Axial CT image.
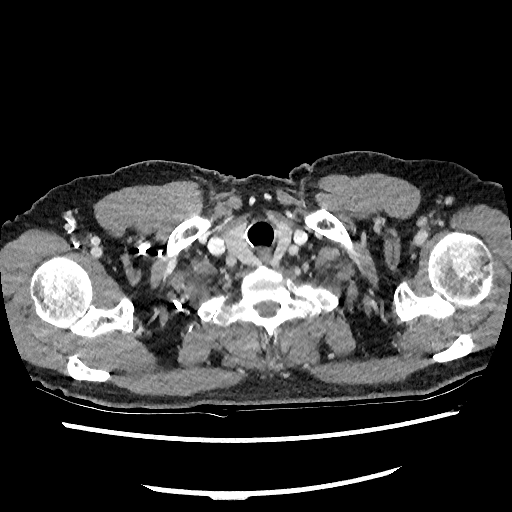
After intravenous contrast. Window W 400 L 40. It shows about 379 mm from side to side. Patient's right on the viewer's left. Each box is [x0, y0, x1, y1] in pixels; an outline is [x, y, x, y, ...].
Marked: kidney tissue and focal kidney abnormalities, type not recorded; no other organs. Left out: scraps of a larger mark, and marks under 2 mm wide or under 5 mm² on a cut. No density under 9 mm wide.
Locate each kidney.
No kidney is on this slice, which lies roughly 29 cm above the level of the kidneys.
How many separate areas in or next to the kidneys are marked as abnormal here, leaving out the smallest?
None.